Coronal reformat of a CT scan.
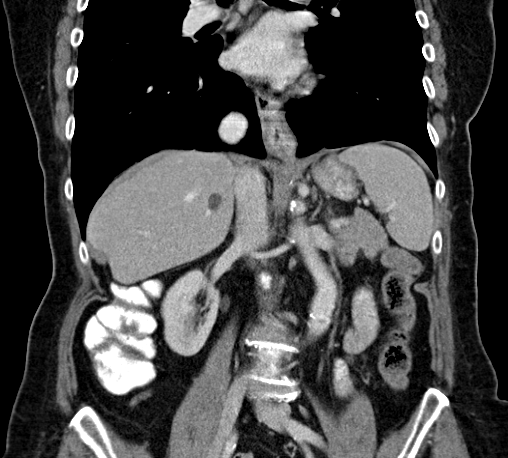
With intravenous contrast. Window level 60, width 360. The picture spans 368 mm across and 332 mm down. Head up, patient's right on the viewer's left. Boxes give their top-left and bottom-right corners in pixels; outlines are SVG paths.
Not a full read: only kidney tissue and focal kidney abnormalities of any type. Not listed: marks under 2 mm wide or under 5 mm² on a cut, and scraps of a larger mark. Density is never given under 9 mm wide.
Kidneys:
Right kidney x1=160 y1=268 x2=223 y2=358. No left kidney on this image.
No focal abnormality is marked in the right kidney on this image.